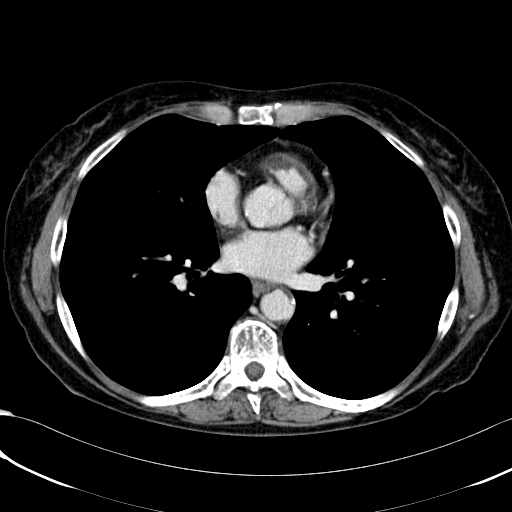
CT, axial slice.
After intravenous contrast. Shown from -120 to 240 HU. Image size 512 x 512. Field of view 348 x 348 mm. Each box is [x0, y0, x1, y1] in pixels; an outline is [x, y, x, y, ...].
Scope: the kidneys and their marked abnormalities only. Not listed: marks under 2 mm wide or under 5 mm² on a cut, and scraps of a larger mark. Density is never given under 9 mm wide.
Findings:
This slice is about 12 cm above the level of the kidneys and shows no kidney.